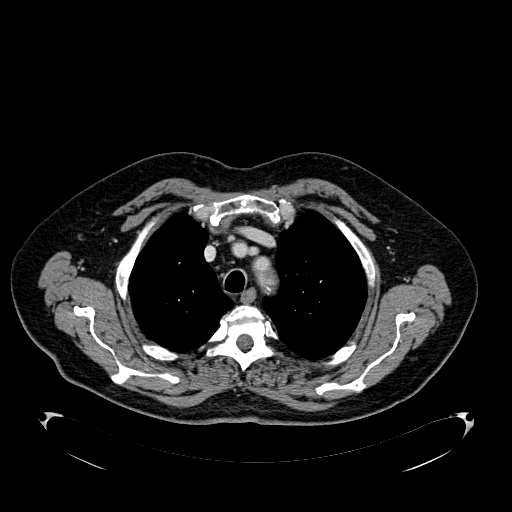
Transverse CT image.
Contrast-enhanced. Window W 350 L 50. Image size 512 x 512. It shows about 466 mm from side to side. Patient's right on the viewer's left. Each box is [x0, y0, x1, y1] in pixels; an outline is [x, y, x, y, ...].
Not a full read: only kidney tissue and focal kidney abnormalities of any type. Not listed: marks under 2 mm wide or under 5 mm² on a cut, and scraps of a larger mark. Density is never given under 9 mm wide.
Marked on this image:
This slice is about 26 cm above the level of the kidneys and shows no kidney.